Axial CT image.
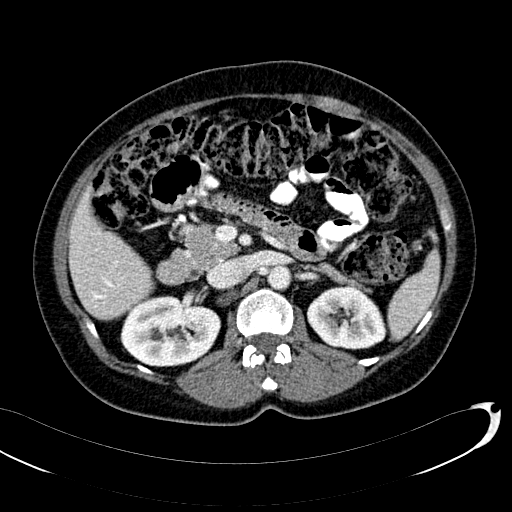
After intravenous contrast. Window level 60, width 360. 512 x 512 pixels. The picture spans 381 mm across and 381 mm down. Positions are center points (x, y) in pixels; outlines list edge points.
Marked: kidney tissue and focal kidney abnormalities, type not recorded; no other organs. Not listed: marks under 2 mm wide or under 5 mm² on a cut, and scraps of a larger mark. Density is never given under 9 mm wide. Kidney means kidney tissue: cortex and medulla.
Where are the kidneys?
Right kidney tissue: outline (160, 297) (176, 298) (177, 300) (179, 300) (182, 309) (194, 308) (195, 306) (199, 306) (200, 308) (212, 310) (218, 316) (220, 323) (219, 331) (216, 334) (214, 343) (212, 344) (211, 348) (202, 356) (197, 357) (192, 361) (188, 361) (187, 363) (176, 364) (175, 366) (171, 367) (156, 367) (142, 363) (125, 348) (124, 344) (122, 343) (122, 329) (124, 328) (126, 317) (128, 316) (130, 310) (135, 308) (142, 302). Left kidney tissue: outline (335, 288) (353, 288) (360, 290) (378, 306) (379, 311) (382, 314) (384, 326) (386, 327) (386, 336) (382, 341) (368, 348) (349, 349) (342, 347) (333, 347) (332, 345) (325, 343) (321, 339) (321, 337) (314, 331) (307, 319) (307, 309) (309, 308) (310, 304) (321, 294) (326, 292) (327, 290).
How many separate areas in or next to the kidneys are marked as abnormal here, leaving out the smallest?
None.
No abnormality is recorded in either kidney on this cut.